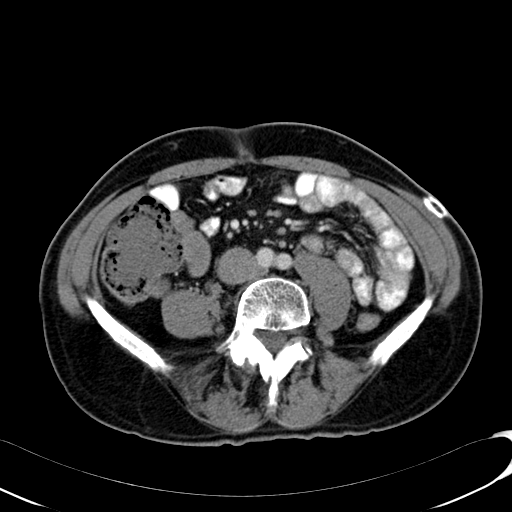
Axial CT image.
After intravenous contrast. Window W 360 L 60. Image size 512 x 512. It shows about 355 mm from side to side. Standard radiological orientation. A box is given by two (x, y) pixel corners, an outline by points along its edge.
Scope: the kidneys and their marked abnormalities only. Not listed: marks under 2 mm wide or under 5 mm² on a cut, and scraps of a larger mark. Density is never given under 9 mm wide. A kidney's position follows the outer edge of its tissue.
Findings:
The slice lies below the level of the kidneys, by less than 3 cm; no kidney tissue is cut.